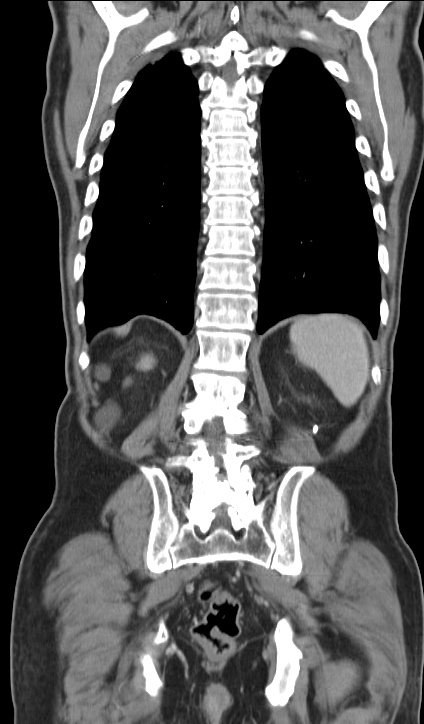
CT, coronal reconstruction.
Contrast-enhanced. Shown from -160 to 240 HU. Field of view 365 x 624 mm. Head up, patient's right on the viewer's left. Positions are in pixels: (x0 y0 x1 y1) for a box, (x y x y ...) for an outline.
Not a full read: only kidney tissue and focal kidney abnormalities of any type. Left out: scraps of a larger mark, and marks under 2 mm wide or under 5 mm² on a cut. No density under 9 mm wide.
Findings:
Right kidney (137 353 156 371). No left kidney on this image.
2.7 x 2.1 cm abnormality of the right kidney, at (93 402 122 434); mean about 5 HU, near water density. Abnormality of the right kidney, 1.6 x 1.5 cm, at (94 363 113 382); separate from the kidney tissue on this cut, joined to it elsewhere; attenuation near 5 HU, close to water in density.